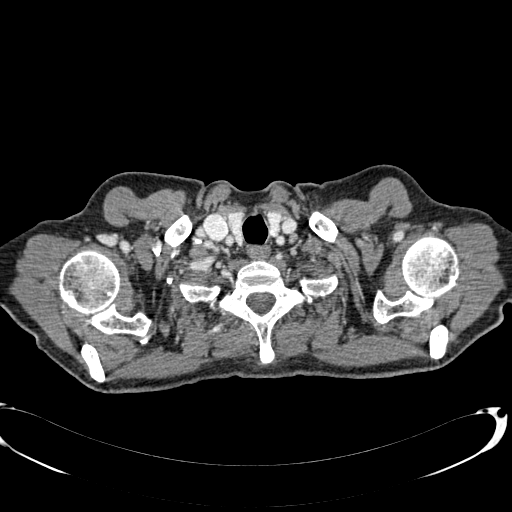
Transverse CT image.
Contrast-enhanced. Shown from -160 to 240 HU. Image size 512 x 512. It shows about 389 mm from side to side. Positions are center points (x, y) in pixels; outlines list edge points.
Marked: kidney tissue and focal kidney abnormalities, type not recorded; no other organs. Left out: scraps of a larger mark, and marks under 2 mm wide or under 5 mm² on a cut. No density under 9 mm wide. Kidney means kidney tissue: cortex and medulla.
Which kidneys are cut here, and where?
No kidney is on this slice, which lies about 28 cm above the level of the kidney.
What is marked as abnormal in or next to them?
None.